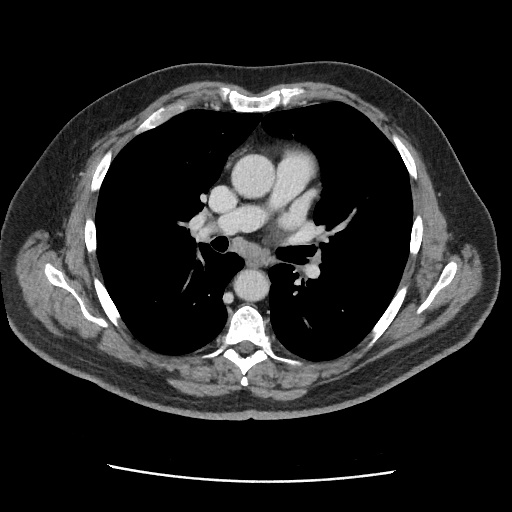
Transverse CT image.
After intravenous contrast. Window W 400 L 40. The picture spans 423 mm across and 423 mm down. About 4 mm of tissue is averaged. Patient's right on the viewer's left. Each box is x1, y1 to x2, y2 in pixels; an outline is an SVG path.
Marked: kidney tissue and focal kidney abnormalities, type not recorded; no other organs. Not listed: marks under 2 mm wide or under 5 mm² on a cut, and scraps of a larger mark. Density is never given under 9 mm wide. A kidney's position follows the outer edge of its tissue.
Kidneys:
The slice lies above the level of the kidneys, by roughly 15 cm; no kidney tissue is cut.